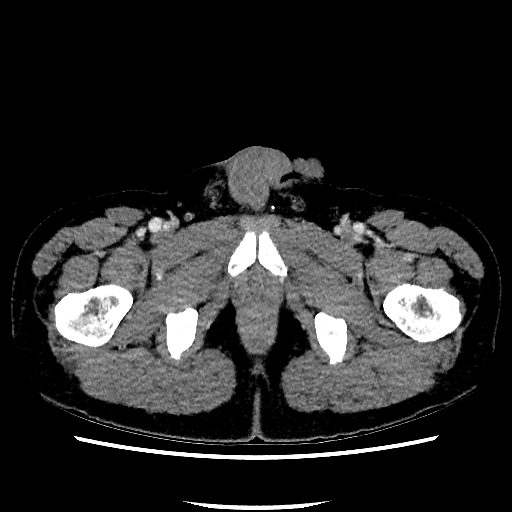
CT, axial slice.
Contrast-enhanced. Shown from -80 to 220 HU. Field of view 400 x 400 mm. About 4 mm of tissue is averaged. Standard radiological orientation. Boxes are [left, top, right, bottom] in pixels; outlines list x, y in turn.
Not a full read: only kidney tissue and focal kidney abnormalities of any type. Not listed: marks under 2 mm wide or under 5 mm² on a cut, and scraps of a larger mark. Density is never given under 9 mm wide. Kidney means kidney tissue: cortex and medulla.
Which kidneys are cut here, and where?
The slice lies below the level of the kidneys, by about 23 cm; no kidney tissue is cut.
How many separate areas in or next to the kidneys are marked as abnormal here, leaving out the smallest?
None.